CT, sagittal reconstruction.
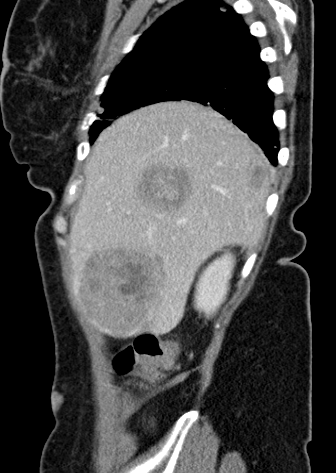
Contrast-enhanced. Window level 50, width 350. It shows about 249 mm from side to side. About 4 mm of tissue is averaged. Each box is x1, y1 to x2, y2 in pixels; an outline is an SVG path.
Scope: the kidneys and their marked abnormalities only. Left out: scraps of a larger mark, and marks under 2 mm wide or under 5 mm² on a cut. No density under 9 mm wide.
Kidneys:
Right kidney tissue: outline M226 253L235 254L233 260L230 290L219 310L207 315L201 313L197 309L195 304L196 289L200 278L208 269L210 263Z.
No focal abnormality is recorded in the right kidney on this cut.